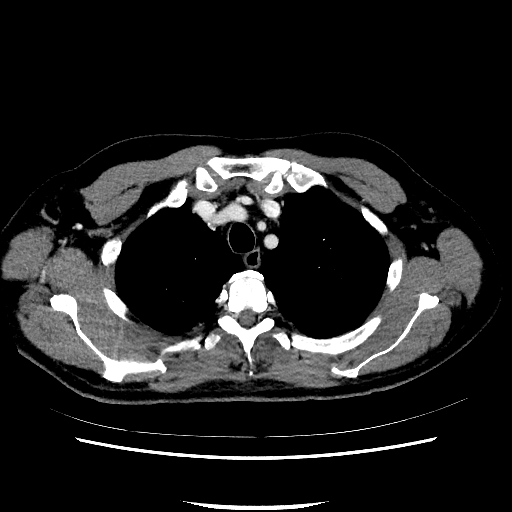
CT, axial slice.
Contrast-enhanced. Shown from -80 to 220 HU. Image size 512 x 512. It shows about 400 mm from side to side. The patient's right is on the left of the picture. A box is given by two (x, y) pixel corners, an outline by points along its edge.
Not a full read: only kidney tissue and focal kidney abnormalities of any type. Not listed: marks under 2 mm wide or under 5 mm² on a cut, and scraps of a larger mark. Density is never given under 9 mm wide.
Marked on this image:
This slice is about 23 cm above the level of the kidneys and shows no kidney.